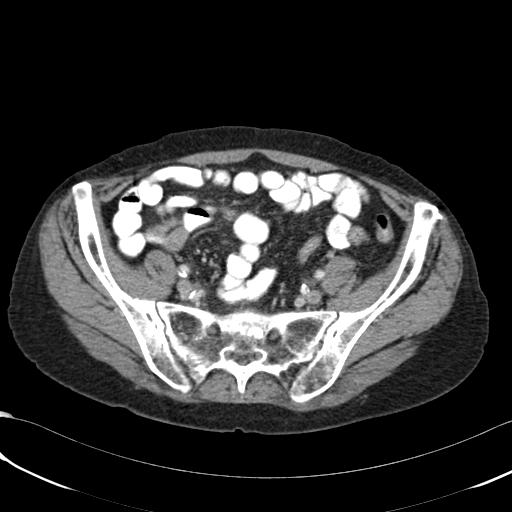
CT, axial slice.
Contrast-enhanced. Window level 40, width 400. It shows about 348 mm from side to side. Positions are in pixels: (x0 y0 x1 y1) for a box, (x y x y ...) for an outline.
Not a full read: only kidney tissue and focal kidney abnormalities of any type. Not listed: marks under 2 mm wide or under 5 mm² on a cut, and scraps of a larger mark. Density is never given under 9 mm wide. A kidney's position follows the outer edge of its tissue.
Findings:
This slice is roughly 7 cm below the level of the kidneys and shows no kidney.